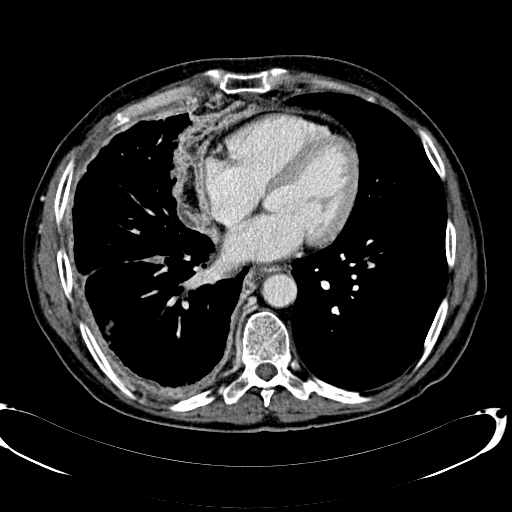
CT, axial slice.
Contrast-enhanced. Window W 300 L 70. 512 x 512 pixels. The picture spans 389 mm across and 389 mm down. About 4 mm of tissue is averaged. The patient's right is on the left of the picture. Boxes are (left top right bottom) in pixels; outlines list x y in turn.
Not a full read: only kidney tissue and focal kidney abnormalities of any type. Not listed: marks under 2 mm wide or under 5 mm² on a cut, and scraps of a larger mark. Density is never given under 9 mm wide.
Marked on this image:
No kidney is on this slice, which lies roughly 10 cm above the level of the kidney.